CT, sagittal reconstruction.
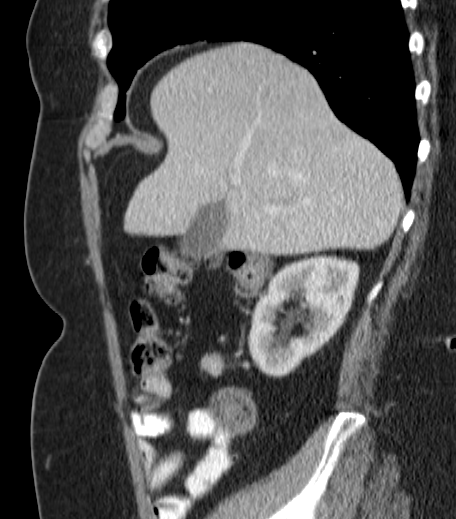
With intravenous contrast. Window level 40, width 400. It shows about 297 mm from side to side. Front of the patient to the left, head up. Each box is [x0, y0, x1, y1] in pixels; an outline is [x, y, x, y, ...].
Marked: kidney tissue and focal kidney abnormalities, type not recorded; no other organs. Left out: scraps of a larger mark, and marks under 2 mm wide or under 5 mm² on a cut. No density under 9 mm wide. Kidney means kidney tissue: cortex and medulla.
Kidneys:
The right renal parenchyma is at [247, 255, 361, 380].
The right kidney shows no marked abnormality here.